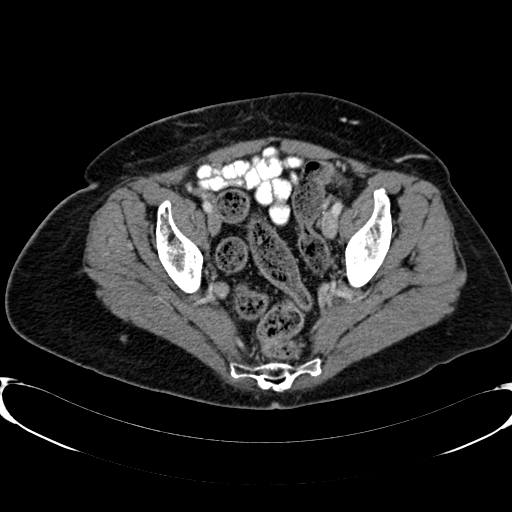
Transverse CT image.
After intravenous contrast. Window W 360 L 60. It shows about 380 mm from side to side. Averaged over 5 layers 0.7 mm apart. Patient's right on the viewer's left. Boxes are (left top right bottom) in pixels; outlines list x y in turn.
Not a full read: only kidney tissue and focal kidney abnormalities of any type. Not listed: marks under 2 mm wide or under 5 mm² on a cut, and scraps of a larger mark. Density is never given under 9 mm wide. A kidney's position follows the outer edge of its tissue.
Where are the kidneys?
No kidney is on this slice, which lies about 12 cm below the level of the kidneys.
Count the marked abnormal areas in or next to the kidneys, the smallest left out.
None.